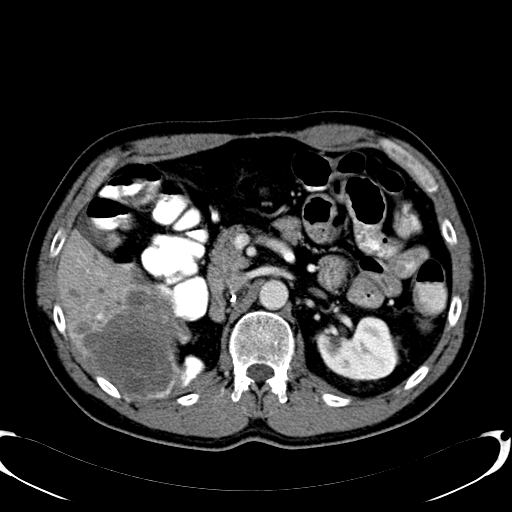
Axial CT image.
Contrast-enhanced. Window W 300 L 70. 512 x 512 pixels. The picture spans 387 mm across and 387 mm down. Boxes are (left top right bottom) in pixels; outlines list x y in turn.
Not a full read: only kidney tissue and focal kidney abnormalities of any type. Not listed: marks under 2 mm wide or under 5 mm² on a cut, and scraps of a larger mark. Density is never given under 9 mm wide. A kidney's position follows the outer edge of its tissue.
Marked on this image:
The right renal fossa holds no kidney. Left kidney tissue: outline (364 318 381 319 388 325 390 335 392 336 393 344 396 348 398 356 398 363 393 372 386 377 379 378 378 380 353 380 352 378 341 376 340 374 333 372 331 369 328 368 327 365 324 363 319 351 318 336 320 333 328 333 331 336 329 341 337 348 340 347 344 341 353 338 353 336 355 335 357 325 359 324 360 320), at the level of its middle third.
[{"finding": "focal abnormality", "kidney": "left", "site": "medial part", "size": "10 x 8 mm", "location": "(328 335 343 349)"}]